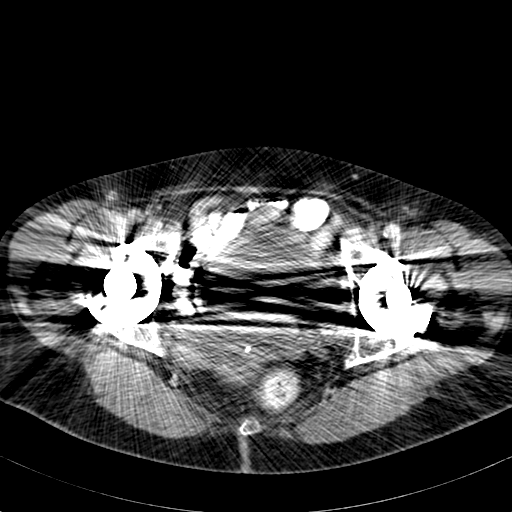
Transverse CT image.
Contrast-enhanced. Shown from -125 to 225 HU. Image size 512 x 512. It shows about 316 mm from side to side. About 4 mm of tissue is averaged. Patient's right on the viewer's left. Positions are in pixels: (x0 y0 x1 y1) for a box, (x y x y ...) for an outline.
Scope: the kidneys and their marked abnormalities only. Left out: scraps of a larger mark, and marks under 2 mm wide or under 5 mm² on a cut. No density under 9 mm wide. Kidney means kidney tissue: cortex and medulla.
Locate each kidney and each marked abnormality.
No kidney is on this slice, which lies roughly 16 cm below the level of the kidneys.